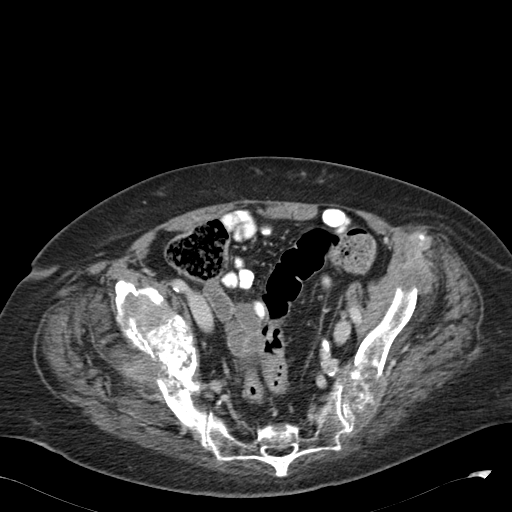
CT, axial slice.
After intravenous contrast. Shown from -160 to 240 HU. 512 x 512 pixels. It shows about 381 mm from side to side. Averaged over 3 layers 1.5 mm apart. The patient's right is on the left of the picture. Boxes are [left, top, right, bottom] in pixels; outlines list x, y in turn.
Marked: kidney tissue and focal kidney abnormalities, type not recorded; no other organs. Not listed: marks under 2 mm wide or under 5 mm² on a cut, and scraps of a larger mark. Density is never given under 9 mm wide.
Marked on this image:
No kidney is on this slice, which lies roughly 9 cm below the level of the kidneys.